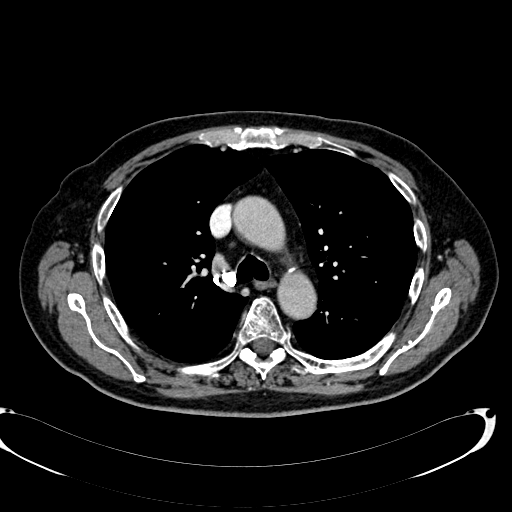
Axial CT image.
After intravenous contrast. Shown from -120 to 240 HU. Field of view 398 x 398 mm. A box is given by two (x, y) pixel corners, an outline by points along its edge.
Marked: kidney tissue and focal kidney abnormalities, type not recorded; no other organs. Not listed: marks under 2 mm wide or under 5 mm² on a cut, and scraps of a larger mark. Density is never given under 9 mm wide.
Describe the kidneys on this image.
The slice lies above the level of the kidneys, by roughly 18 cm; no kidney tissue is cut.